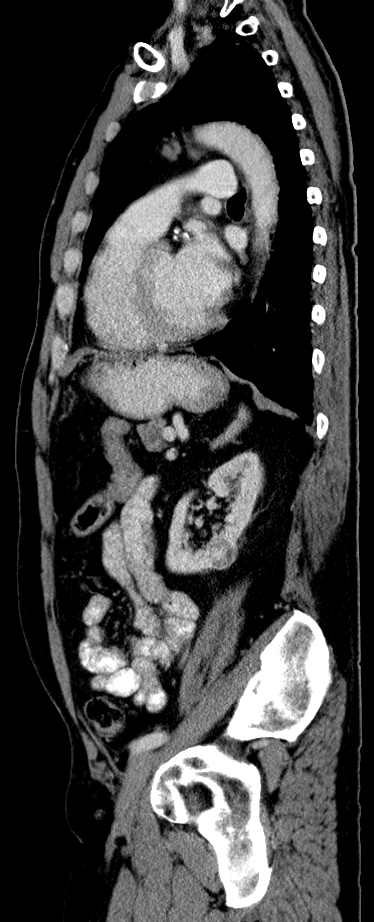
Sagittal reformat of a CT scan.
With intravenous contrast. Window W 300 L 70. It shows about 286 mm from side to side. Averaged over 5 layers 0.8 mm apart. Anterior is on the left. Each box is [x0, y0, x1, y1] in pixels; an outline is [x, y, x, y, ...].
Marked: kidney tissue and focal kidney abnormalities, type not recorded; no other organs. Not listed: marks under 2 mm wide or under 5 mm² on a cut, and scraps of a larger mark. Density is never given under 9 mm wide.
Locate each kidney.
Left kidney tissue: in two parts, outline [191, 491, 194, 491, 195, 493, 188, 508, 188, 513, 182, 535, 182, 545, 186, 550, 191, 552, 194, 552, 202, 549, 202, 552, 206, 555, 204, 561, 208, 564, 208, 568, 196, 573, 175, 573, 170, 571, 166, 565, 166, 554, 169, 543, 169, 531, 176, 505, 185, 494] and outline [245, 451, 254, 451, 258, 454, 263, 469, 263, 478, 261, 482, 260, 492, 256, 500, 251, 519, 242, 533, 242, 541, 239, 547, 224, 538, 213, 537, 214, 534, 219, 533, 225, 526, 226, 516, 229, 513, 230, 504, 233, 500, 233, 494, 232, 493, 230, 496, 226, 497, 218, 497, 209, 489, 208, 480, 214, 470, 239, 453].
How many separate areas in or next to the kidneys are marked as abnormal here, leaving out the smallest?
One.
The left kidney has a lesion of 28 mm, posterior part, outline [214, 537, 226, 538, 238, 546, 238, 555, 236, 560, 226, 570, 211, 569, 204, 562, 206, 556, 202, 551, 205, 548, 205, 546, 209, 540]; about 90 HU inside, hypodense to the adjacent parenchyma (120 HU).